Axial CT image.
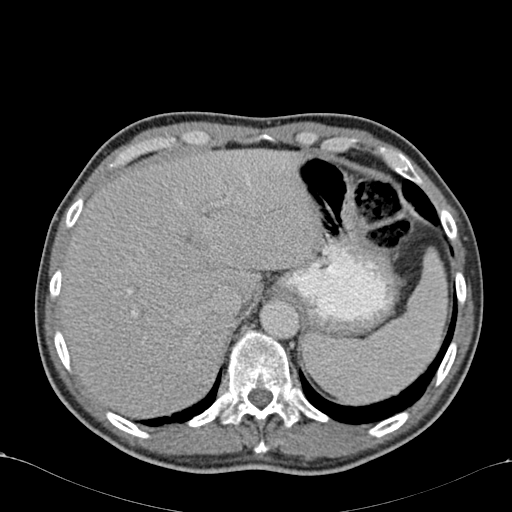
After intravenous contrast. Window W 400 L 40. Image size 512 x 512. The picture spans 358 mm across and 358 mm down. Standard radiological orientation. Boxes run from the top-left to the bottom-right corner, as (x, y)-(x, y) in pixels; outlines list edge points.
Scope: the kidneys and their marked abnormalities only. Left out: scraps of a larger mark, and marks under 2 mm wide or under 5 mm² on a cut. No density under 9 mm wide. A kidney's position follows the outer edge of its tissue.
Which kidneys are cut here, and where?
This slice is about 3 cm above the level of the kidney and shows no kidney.
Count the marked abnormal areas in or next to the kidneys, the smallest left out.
None.